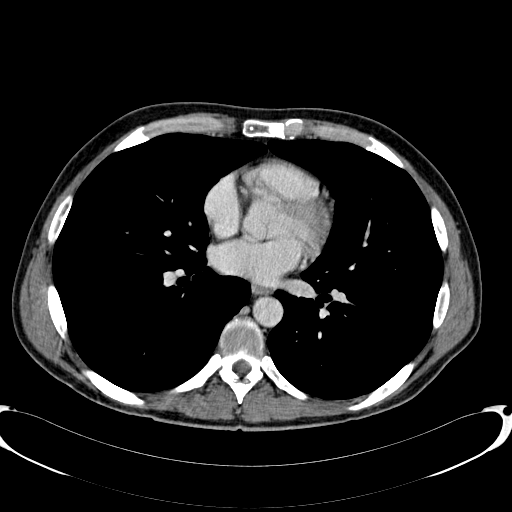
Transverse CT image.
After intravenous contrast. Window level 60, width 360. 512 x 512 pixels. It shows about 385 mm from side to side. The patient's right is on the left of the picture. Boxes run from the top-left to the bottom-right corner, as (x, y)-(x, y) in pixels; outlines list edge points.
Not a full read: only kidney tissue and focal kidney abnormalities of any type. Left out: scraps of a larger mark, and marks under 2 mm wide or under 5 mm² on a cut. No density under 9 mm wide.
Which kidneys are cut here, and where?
This slice is roughly 13 cm above the level of the kidneys and shows no kidney.
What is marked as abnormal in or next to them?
None.